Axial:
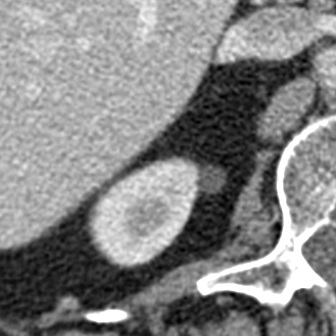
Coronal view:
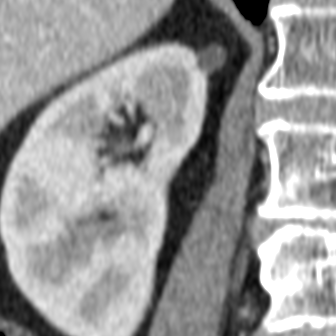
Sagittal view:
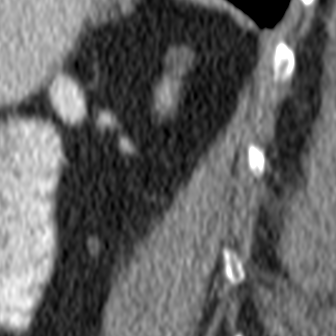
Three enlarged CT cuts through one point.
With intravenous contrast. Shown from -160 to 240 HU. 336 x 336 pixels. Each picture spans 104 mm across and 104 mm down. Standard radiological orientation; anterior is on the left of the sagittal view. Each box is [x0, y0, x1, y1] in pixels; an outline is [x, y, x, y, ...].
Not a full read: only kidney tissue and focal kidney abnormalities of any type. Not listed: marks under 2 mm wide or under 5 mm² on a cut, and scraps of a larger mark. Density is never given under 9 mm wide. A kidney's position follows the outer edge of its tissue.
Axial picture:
Right kidney [88, 155, 201, 268], cut through its upper third.
The right kidney has a focal abnormality of 11 x 9 mm, anteromedial part, outline [198, 166, 219, 166, 227, 174, 225, 178, 225, 185, 222, 186, 217, 191, 205, 191, 201, 194, 195, 193, 197, 190, 195, 182, 197, 180, 197, 172, 196, 169]; average density 0 HU, near water density.
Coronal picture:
Right kidney [0, 41, 212, 335].
10 x 9 mm focal abnormality of the right kidney, medial upper third, outline [212, 43, 217, 43, 225, 49, 225, 60, 218, 70, 213, 71, 210, 74, 205, 74, 199, 68, 197, 64, 196, 53, 202, 51].
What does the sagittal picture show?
Right kidney tissue: [155, 70, 183, 116].
Focal abnormality of the right kidney, upper third, 9 x 8 mm, outline [176, 46, 186, 47, 191, 53, 191, 65, 189, 70, 185, 74, 175, 74, 168, 68, 167, 65, 167, 56, 173, 48].
The focal abnormality at [193, 164, 229, 196] (axial), [194, 41, 227, 76] (coronal) and [165, 44, 193, 76] (sagittal) is one and the same: right kidney, anteromedial upper third, transverse 10 mm, AP 9 mm, craniocaudal 10 mm.